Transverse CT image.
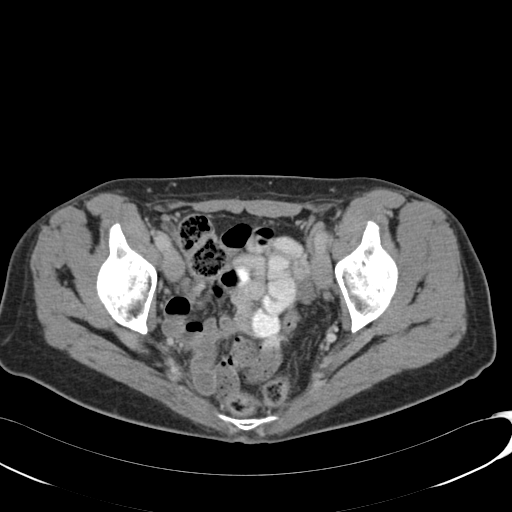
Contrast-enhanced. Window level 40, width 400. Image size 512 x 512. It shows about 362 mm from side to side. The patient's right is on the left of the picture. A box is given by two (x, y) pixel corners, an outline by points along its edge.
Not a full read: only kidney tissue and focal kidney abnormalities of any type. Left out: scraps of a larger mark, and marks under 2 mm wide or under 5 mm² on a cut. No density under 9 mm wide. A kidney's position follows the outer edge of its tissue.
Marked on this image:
This slice is about 16 cm below the level of the kidneys and shows no kidney.